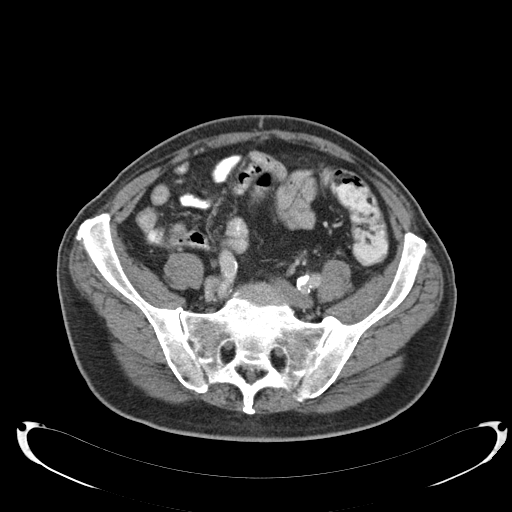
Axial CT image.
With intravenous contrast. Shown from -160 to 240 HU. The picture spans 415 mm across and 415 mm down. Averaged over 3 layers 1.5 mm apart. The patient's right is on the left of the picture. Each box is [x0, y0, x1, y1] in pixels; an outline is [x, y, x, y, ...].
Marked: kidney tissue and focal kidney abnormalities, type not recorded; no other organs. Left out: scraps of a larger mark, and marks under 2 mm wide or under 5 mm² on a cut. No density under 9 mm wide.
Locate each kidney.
The slice lies below the level of the kidneys, by roughly 6 cm; no kidney tissue is cut.
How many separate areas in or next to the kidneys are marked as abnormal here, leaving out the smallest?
None.